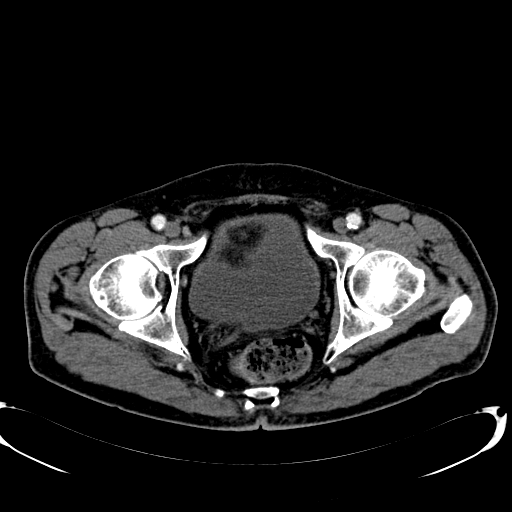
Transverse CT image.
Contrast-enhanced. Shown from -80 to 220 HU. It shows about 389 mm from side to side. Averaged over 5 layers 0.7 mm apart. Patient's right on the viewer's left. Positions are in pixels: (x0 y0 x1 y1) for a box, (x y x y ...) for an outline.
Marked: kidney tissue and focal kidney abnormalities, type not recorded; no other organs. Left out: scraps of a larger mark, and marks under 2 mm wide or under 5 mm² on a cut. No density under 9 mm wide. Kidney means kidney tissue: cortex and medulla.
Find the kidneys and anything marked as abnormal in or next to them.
This slice is roughly 17 cm below the level of the kidney and shows no kidney.